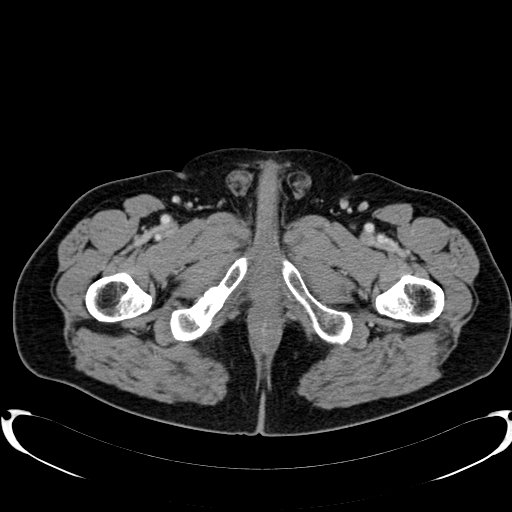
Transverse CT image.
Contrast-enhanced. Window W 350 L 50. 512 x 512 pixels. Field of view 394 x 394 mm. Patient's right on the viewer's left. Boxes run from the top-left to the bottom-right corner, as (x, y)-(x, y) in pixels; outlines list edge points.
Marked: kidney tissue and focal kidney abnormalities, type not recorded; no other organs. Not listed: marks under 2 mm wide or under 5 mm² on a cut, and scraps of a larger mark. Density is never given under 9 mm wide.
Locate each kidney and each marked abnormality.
This slice is roughly 23 cm below the level of the kidneys and shows no kidney.